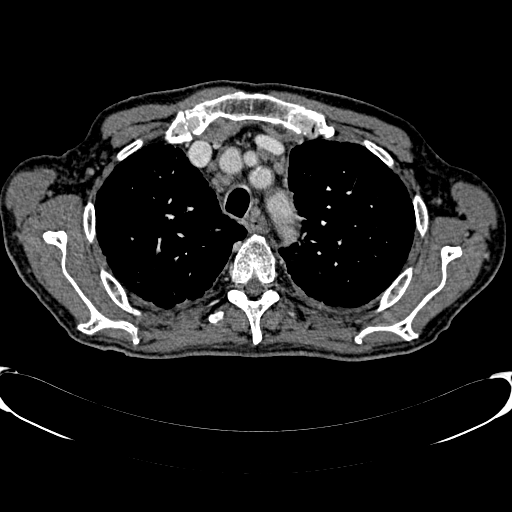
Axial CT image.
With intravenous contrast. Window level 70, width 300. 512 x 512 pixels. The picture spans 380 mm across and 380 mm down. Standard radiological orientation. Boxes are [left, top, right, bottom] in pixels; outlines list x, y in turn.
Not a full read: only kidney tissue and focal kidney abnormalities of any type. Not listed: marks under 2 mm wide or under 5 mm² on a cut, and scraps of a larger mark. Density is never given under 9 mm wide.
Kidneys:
The slice lies above the level of the kidneys, by about 21 cm; no kidney tissue is cut.